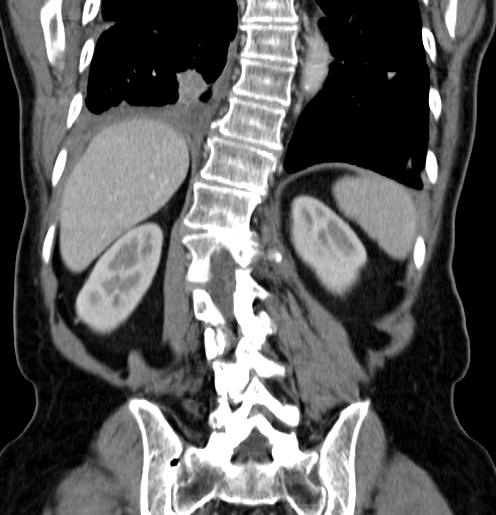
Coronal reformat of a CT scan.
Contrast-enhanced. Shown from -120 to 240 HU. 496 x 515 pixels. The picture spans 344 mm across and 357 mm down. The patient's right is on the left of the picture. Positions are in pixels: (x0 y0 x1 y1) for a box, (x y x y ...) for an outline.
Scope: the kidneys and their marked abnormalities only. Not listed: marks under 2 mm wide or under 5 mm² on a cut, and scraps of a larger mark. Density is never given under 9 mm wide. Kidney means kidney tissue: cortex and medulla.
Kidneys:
Right kidney tissue: outline (144 223 156 223 163 236 161 254 157 261 155 273 147 285 143 295 132 311 115 328 95 329 89 326 78 316 77 307 80 293 95 271 97 262 108 249 119 238 134 229 140 227). Left kidney tissue: outline (303 195 307 195 318 200 333 210 350 225 362 242 363 247 367 253 364 264 342 292 335 292 329 288 320 274 306 262 298 248 292 242 292 222 294 219 295 199).
No focal abnormality is marked in either kidney on this image.